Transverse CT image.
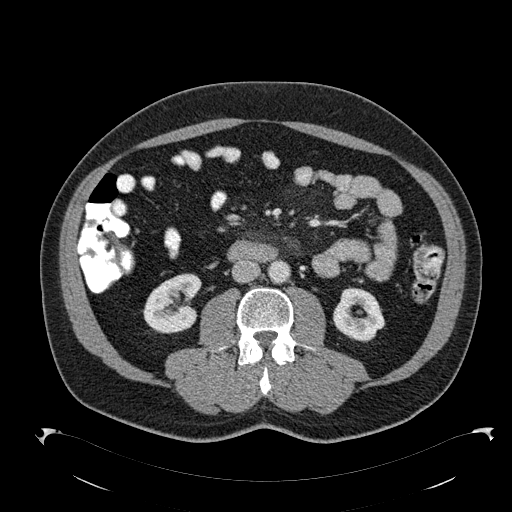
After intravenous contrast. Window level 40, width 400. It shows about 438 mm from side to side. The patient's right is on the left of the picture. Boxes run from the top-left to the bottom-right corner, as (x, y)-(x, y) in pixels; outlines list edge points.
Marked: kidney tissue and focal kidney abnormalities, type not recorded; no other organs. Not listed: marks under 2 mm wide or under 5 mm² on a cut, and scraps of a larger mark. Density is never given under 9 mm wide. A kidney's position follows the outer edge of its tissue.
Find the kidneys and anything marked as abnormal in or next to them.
Right kidney (142, 272)-(203, 335). Left kidney tissue: (333, 287)-(386, 342), at the level of its lower third.
The right kidney shows no marked focal abnormality here.